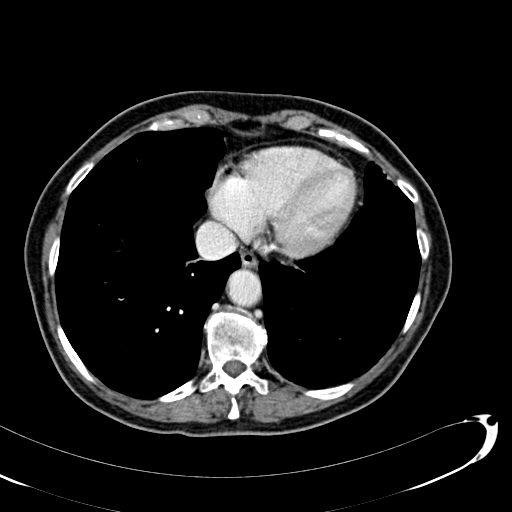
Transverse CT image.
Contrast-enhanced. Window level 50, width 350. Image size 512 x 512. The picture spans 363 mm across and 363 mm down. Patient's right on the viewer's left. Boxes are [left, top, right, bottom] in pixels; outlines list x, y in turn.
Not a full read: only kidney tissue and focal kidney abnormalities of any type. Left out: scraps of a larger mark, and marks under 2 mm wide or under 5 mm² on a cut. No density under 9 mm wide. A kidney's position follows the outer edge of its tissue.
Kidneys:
This slice is about 6 cm above the level of the kidneys and shows no kidney.